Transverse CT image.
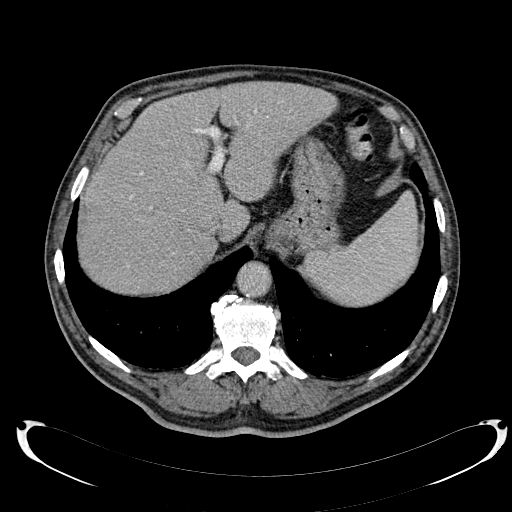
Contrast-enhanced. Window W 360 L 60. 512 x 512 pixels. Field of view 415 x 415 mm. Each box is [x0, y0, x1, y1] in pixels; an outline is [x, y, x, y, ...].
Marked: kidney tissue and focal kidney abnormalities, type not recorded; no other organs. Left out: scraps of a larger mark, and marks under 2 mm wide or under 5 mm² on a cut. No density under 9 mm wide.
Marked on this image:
The slice lies above the level of the kidneys, by roughly 5 cm; no kidney tissue is cut.